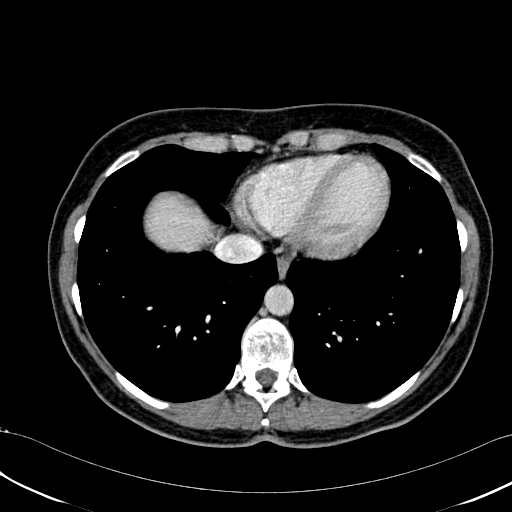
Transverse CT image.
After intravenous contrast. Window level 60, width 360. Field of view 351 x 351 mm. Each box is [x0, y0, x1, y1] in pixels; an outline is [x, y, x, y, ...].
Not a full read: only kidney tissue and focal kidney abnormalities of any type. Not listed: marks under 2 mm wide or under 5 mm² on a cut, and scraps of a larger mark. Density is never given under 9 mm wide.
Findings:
This slice is roughly 4 cm above the level of the kidneys and shows no kidney.